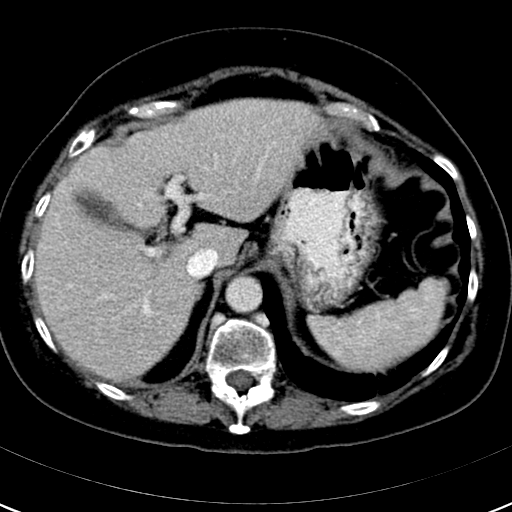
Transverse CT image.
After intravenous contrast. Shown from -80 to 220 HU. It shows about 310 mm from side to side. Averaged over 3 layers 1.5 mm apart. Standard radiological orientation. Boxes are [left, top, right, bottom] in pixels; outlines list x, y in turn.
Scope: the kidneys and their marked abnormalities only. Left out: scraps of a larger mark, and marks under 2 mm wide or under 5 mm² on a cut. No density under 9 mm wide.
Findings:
No kidney is on this slice, which lies less than 3 cm above the level of the kidneys.